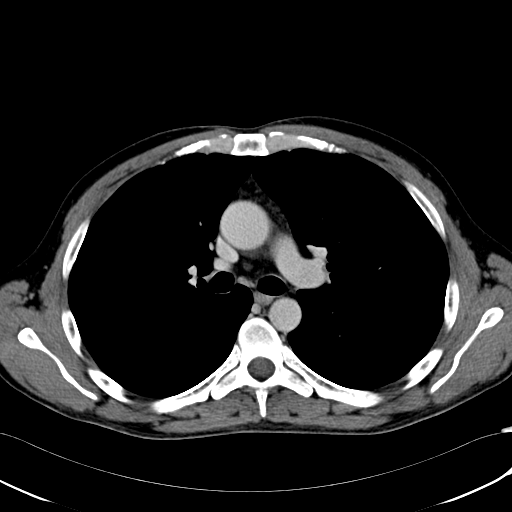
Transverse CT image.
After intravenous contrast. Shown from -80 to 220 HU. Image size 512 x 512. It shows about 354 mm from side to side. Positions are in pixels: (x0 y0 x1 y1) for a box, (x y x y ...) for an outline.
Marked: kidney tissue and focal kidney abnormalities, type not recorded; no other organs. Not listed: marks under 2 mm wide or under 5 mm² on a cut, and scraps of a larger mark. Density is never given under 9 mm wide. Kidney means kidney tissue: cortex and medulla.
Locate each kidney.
The slice lies above the level of the kidneys, by about 19 cm; no kidney tissue is cut.
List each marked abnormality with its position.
None.